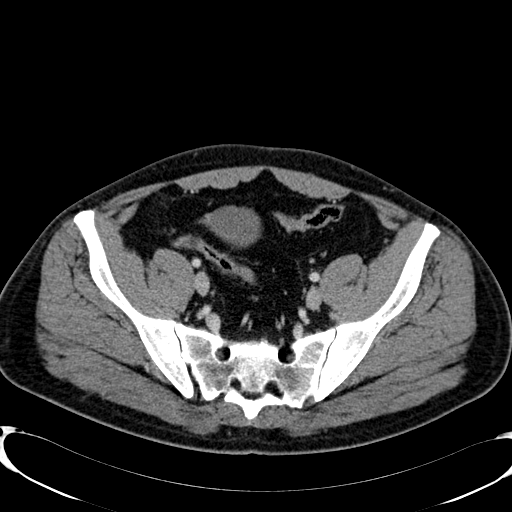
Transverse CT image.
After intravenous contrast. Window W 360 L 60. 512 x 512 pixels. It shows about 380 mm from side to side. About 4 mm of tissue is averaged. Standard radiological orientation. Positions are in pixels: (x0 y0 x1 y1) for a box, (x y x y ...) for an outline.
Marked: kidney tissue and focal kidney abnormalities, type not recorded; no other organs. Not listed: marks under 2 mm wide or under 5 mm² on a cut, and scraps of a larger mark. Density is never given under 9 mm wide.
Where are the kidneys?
No kidney is on this slice, which lies about 15 cm below the level of the kidneys.
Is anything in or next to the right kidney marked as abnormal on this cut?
No.
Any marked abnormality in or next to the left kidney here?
No.